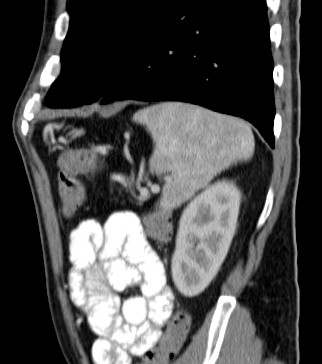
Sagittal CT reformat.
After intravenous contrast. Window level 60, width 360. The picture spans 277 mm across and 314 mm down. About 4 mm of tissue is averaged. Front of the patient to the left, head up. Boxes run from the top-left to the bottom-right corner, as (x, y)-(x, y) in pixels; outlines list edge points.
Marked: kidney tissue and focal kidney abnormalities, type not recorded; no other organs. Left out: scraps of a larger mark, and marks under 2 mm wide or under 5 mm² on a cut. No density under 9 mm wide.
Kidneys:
Left kidney tissue: (169, 179)-(243, 299).